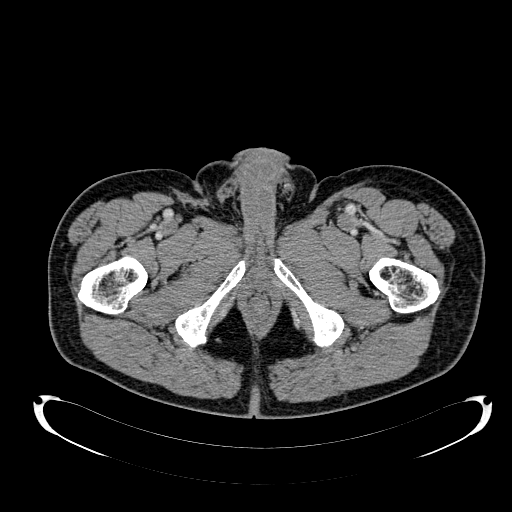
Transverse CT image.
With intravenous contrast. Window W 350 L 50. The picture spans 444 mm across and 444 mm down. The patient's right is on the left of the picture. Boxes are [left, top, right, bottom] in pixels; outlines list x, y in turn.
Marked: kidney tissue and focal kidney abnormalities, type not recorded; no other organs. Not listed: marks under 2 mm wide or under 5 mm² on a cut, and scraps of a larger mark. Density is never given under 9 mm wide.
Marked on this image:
The slice lies below the level of the kidneys, by roughly 22 cm; no kidney tissue is cut.